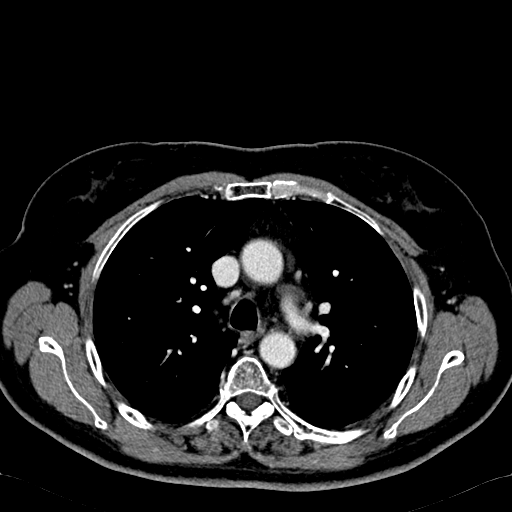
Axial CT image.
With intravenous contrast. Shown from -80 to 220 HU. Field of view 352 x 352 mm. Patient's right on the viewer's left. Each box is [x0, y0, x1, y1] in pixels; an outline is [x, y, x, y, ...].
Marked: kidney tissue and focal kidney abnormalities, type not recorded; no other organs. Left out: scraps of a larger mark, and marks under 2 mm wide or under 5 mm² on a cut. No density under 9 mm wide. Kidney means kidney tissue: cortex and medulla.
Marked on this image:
The slice lies above the level of the kidney, by roughly 18 cm; no kidney tissue is cut.